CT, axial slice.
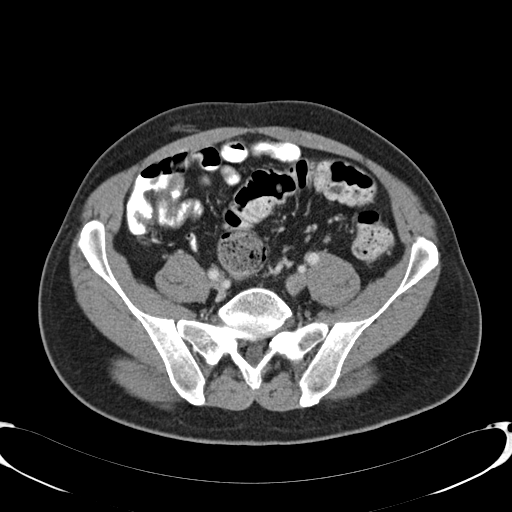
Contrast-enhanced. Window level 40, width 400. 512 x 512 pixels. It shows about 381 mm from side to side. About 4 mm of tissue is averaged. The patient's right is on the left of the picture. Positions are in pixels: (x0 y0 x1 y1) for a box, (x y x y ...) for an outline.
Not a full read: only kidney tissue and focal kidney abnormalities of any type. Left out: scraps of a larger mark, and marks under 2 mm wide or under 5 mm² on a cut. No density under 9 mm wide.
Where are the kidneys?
The slice lies below the level of the kidneys, by about 9 cm; no kidney tissue is cut.
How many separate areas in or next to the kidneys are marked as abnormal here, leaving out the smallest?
None.